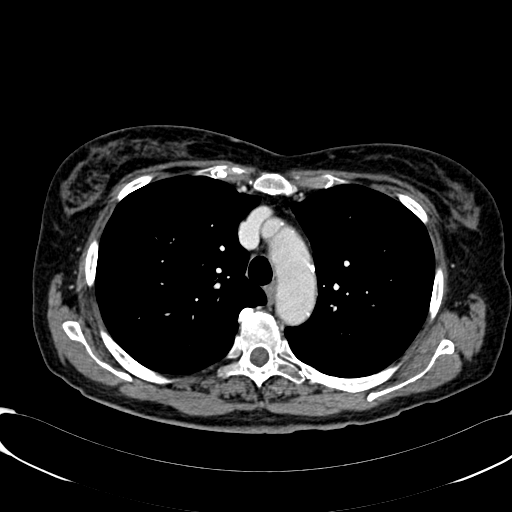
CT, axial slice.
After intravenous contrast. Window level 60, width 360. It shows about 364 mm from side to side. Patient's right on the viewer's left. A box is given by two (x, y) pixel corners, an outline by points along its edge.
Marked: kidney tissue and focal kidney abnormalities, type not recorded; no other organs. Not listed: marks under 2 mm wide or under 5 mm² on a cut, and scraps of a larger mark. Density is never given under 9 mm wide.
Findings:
No kidney is on this slice, which lies about 21 cm above the level of the kidneys.